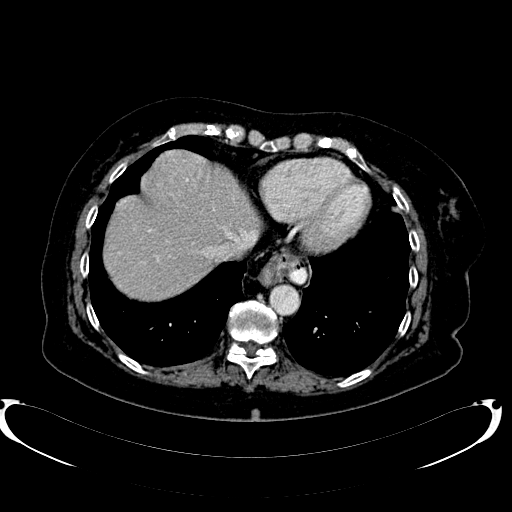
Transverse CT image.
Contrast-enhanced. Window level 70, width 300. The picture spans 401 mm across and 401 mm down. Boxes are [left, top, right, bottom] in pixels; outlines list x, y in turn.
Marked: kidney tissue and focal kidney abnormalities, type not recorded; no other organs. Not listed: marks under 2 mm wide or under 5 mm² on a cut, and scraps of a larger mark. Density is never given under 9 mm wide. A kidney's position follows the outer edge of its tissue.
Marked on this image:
No kidney is on this slice, which lies roughly 5 cm above the level of the kidneys.